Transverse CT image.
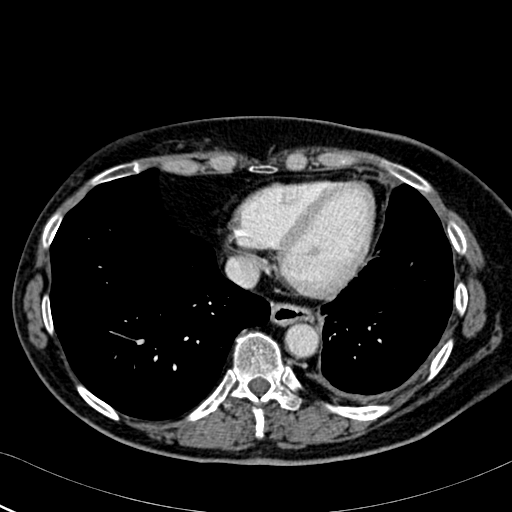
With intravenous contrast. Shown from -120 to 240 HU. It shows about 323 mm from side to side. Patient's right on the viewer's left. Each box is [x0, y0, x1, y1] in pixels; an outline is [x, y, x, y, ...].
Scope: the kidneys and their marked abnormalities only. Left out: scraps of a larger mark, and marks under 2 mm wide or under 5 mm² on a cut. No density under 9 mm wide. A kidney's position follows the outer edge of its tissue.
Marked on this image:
This slice is about 8 cm above the level of the kidneys and shows no kidney.